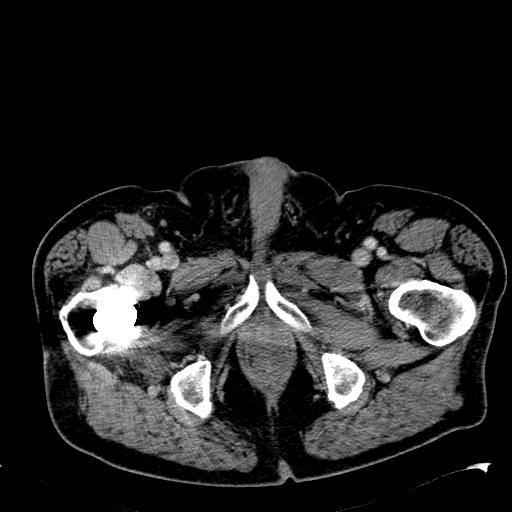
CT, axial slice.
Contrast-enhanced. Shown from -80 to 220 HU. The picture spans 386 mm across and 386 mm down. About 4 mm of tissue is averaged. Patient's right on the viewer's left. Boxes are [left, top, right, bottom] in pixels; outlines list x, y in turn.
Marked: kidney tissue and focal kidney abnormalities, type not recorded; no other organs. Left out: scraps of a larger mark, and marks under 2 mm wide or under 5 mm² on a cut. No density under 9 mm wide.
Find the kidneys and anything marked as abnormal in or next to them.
No kidney is on this slice, which lies roughly 18 cm below the level of the kidney.